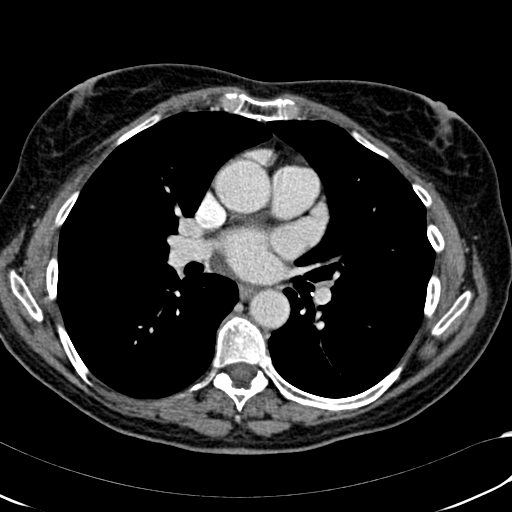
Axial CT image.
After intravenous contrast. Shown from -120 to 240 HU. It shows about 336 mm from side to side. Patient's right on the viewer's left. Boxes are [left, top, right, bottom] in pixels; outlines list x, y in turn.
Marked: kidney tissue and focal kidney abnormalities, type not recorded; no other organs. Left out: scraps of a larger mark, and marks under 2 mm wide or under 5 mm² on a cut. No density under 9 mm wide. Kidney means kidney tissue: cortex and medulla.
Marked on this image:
The slice lies above the level of the kidneys, by about 13 cm; no kidney tissue is cut.